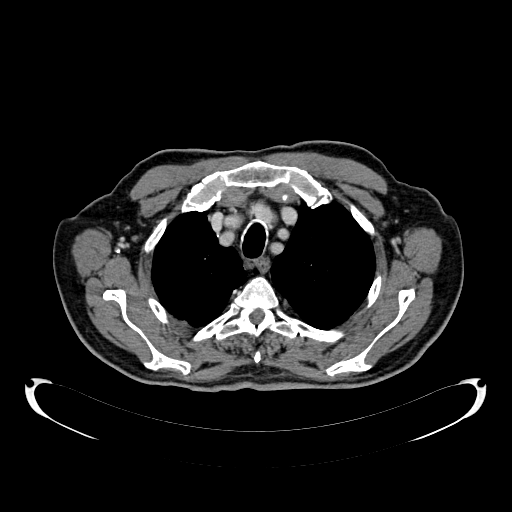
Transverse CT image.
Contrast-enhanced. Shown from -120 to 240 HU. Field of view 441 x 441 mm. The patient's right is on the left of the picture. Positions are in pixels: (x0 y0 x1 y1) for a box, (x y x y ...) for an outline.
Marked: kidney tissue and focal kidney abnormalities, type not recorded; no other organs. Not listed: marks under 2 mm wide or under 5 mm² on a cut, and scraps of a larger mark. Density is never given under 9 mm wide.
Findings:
This slice is about 23 cm above the level of the kidneys and shows no kidney.